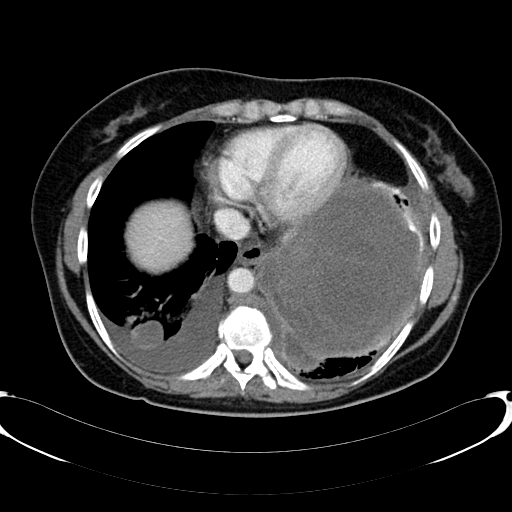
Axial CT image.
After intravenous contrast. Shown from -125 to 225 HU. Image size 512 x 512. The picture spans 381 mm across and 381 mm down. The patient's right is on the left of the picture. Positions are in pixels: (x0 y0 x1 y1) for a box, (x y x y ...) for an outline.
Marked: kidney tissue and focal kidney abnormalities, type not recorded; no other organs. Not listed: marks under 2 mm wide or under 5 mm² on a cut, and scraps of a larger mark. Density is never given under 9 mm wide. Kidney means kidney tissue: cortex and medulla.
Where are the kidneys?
This slice is about 5 cm above the level of the kidneys and shows no kidney.
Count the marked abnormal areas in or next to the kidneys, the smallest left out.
None.